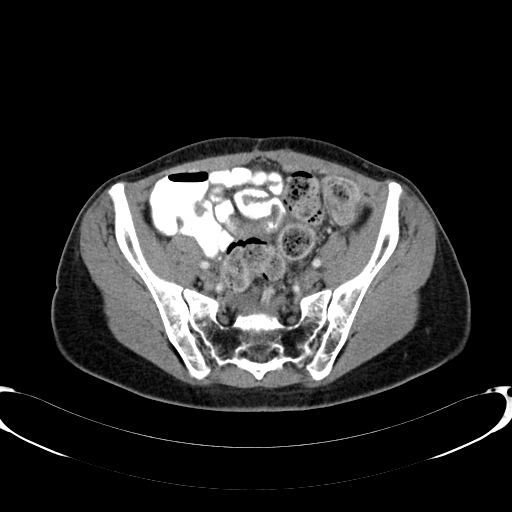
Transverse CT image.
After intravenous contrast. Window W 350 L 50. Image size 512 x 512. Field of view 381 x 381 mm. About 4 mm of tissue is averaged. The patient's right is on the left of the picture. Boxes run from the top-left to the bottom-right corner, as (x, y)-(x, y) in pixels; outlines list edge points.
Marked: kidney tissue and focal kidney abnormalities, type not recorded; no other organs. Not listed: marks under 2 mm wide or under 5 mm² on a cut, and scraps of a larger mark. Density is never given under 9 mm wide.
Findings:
The slice lies below the level of the kidneys, by roughly 8 cm; no kidney tissue is cut.